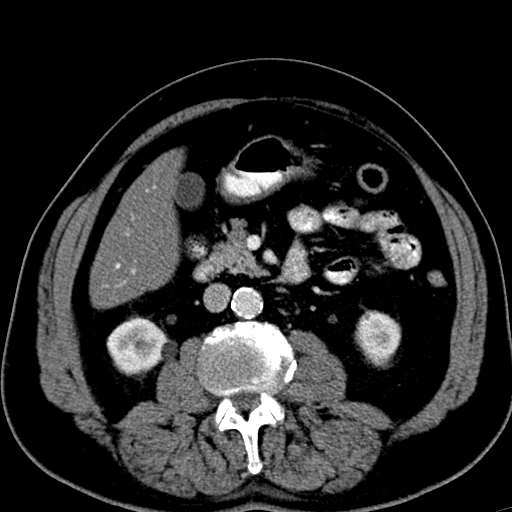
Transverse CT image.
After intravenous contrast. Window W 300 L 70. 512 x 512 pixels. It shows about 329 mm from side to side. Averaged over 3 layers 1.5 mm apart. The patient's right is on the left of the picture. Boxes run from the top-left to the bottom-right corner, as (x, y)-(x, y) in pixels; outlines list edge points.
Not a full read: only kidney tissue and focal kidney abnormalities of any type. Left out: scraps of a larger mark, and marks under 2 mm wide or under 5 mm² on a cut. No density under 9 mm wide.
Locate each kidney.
Right kidney tissue: outline (133, 319) (149, 320) (166, 336) (169, 342) (164, 346) (162, 351) (162, 356) (164, 361) (160, 361) (153, 367) (146, 370) (138, 372) (126, 372) (121, 370) (116, 365) (114, 358) (108, 350) (108, 340) (110, 336) (121, 325), cut through its lower pole. Left kidney tissue: outline (369, 312) (383, 313) (394, 319) (400, 329) (400, 336) (398, 340) (399, 346) (385, 366) (378, 365) (369, 357) (359, 346) (357, 341) (357, 328) (359, 325) (359, 321) (363, 318) (367, 320) (368, 319) (370, 317) (368, 315); the slice crosses its lower pole.
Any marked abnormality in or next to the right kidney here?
Yes. The right kidney has an abnormality of 15 x 10 mm, medial part, at (161, 340)-(179, 364); about 5 HU inside, close to water in density.
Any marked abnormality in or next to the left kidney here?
Yes. Abnormality of the left kidney, at (364, 314)-(371, 321); under 5 mm on this cut.